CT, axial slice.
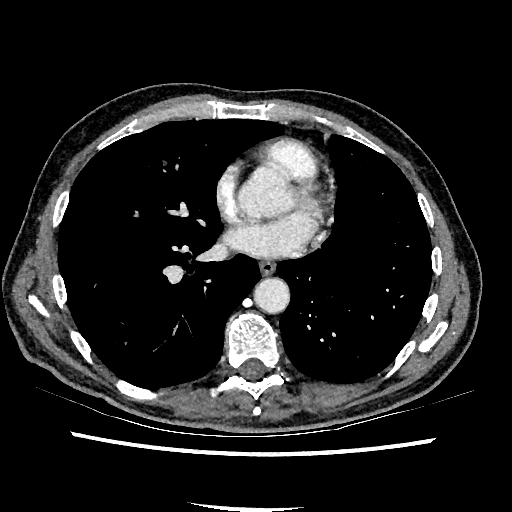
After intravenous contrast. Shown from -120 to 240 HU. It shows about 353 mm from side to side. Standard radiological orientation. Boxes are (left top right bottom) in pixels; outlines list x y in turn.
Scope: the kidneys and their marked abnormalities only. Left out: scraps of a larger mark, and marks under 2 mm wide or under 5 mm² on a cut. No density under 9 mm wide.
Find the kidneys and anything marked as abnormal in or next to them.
This slice is about 9 cm above the level of the kidneys and shows no kidney.